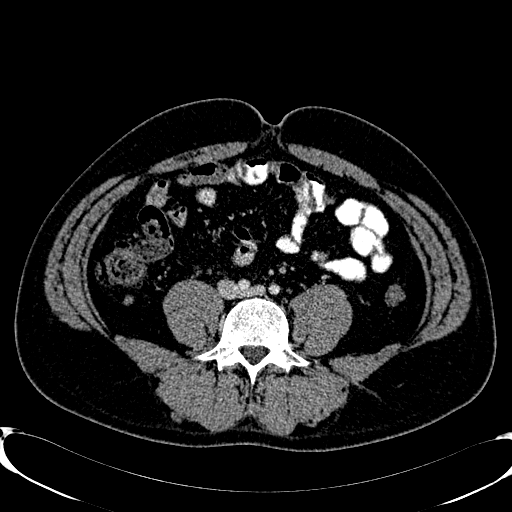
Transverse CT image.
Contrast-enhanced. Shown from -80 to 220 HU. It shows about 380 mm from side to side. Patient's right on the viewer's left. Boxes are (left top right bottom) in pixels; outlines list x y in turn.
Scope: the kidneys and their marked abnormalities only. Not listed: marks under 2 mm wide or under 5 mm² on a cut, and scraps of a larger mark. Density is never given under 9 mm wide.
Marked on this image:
The slice lies below the level of the kidneys, by roughly 6 cm; no kidney tissue is cut.